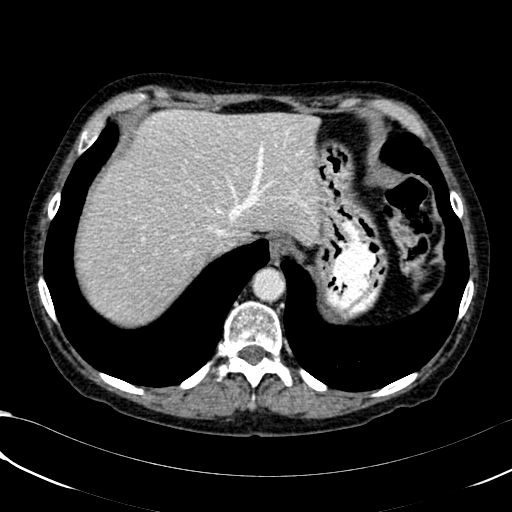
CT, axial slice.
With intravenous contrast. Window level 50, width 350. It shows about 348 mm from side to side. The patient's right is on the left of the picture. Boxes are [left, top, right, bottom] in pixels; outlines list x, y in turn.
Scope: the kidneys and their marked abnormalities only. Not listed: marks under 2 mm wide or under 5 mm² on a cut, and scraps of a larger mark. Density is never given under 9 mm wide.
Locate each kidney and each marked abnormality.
The slice lies above the level of the kidneys, by about 3 cm; no kidney tissue is cut.